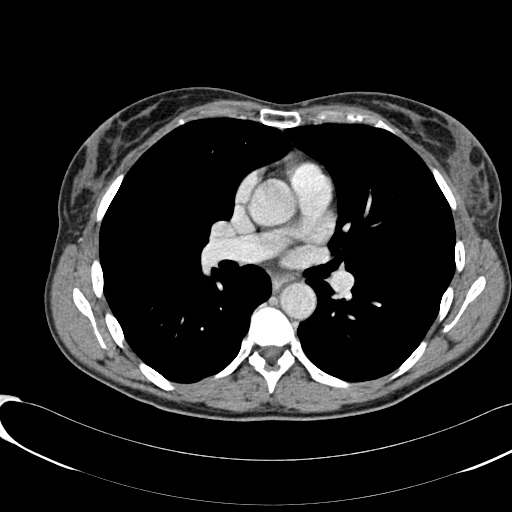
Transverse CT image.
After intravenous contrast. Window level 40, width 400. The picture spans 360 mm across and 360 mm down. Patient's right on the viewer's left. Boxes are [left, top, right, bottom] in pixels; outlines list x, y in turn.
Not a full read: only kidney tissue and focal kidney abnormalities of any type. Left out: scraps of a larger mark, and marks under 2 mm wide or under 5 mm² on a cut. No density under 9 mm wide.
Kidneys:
This slice is roughly 11 cm above the level of the kidneys and shows no kidney.